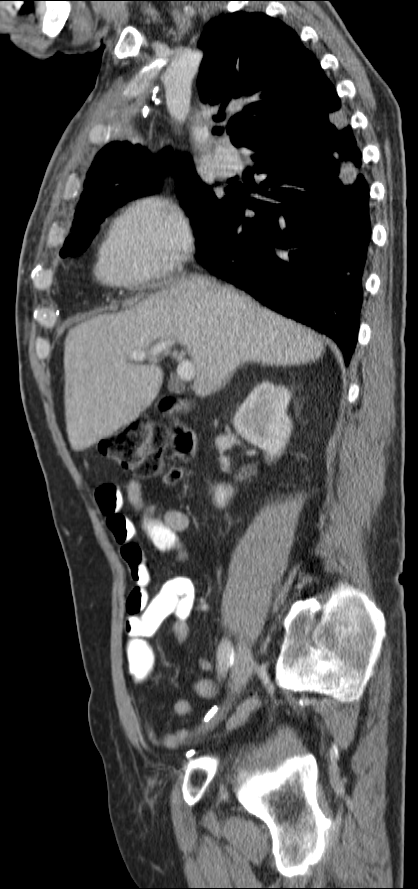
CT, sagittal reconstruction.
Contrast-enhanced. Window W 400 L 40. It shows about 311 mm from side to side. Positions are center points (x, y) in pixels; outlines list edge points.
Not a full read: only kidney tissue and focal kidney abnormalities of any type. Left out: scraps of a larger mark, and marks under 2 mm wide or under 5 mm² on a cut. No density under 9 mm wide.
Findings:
Right kidney tissue: in two parts, outline (218, 484) (231, 484) (233, 486) (232, 496) (225, 505) (217, 505) (214, 503) (214, 495) (218, 488) and outline (263, 381) (271, 381) (276, 385) (283, 385) (291, 393) (287, 412) (291, 419) (292, 430) (286, 449) (277, 457) (276, 460) (267, 460) (266, 454) (259, 448) (241, 437) (235, 431) (233, 425) (234, 414) (239, 406) (249, 393).
No focal abnormality is marked in the right kidney on this image.